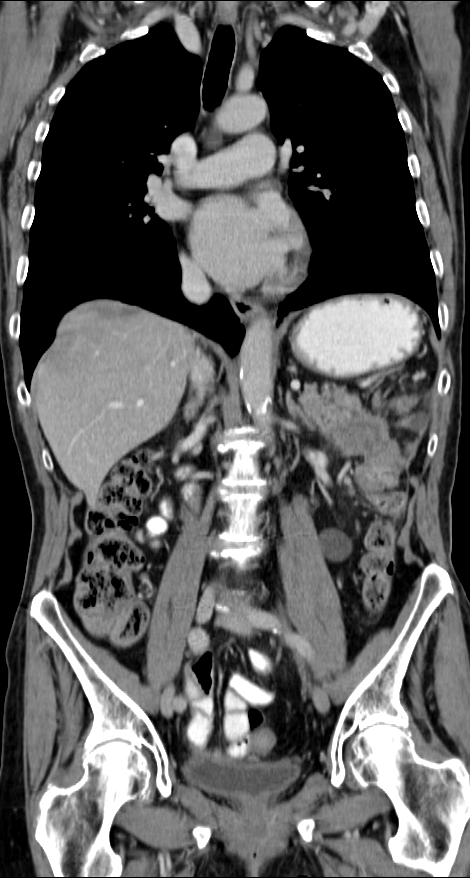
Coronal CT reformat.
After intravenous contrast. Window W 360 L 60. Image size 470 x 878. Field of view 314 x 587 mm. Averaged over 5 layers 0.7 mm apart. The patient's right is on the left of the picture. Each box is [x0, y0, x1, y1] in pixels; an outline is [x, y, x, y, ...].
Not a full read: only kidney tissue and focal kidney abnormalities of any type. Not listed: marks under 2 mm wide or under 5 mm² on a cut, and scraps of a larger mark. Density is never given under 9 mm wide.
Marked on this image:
No right kidney on this image. On the left, this cut meets only the lesion; it joins the kidney tissue on other slices.
- 25 x 21 mm lesion of the left kidney, at [317, 527, 353, 564]; attenuation near 10 HU, near water density.